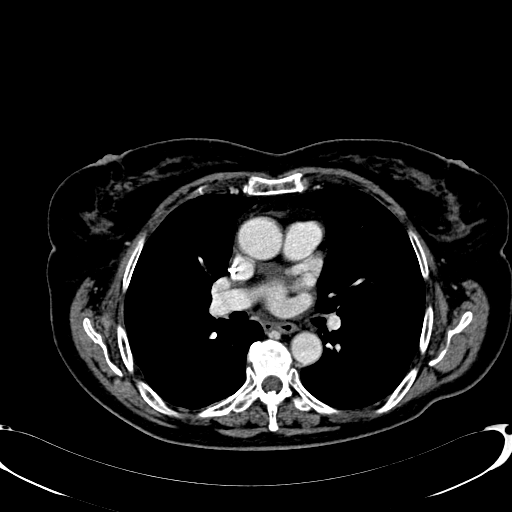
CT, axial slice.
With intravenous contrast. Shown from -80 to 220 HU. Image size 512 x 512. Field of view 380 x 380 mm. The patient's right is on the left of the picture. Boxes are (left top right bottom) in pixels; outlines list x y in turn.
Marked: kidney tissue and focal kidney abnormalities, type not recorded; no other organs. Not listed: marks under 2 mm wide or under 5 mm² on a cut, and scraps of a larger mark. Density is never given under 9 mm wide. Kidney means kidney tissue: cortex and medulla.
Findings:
No kidney is on this slice, which lies roughly 14 cm above the level of the kidneys.